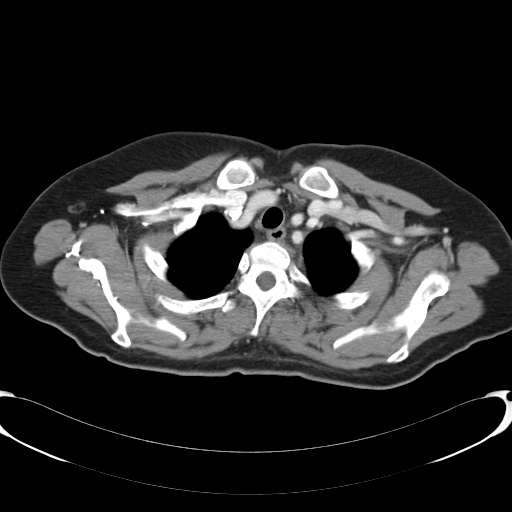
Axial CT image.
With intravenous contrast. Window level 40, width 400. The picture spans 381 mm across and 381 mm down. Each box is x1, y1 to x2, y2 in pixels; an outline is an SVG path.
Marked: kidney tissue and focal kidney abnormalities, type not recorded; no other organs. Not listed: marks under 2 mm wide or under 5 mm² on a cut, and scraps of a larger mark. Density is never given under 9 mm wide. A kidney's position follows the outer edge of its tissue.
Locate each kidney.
No kidney is on this slice, which lies roughly 19 cm above the level of the kidneys.
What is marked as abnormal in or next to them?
None.